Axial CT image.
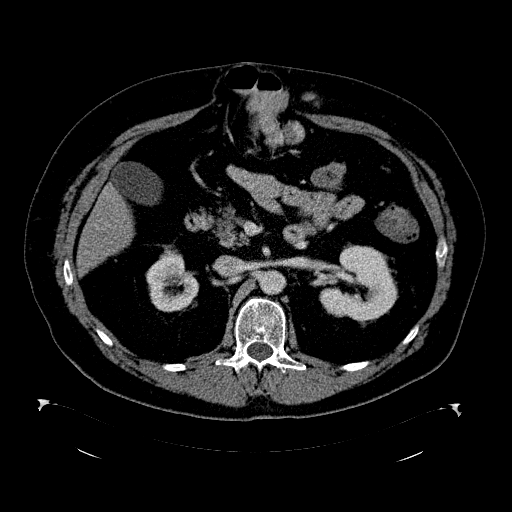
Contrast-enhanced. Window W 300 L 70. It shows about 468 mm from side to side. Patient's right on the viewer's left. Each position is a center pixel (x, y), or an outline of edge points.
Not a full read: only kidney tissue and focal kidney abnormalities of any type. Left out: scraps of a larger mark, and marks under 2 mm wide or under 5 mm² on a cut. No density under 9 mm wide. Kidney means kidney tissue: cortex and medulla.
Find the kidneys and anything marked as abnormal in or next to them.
Right kidney tissue: outline (171, 253) (177, 253) (183, 258) (185, 264) (185, 275) (187, 277) (192, 277) (196, 279) (199, 285) (196, 296) (189, 305) (179, 311) (168, 312) (160, 310) (153, 306) (150, 300) (147, 272) (149, 268) (159, 259). Left kidney tissue: outline (356, 246) (364, 246) (370, 248) (380, 254) (385, 259) (397, 290) (397, 300) (395, 304) (384, 315) (372, 321) (358, 321) (348, 317) (335, 315) (330, 312) (320, 300) (320, 293) (323, 290) (332, 287) (339, 289) (344, 294) (359, 296) (365, 301) (367, 299) (369, 293) (368, 290) (356, 282) (356, 277) (354, 274) (352, 272) (346, 271) (340, 261) (340, 255) (347, 248).
No focal abnormality is recorded in either kidney on this cut.